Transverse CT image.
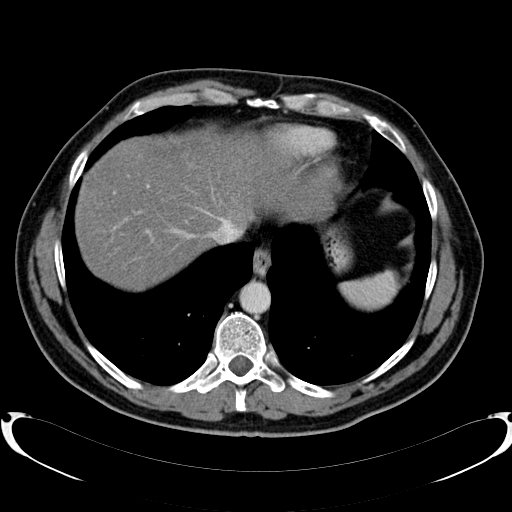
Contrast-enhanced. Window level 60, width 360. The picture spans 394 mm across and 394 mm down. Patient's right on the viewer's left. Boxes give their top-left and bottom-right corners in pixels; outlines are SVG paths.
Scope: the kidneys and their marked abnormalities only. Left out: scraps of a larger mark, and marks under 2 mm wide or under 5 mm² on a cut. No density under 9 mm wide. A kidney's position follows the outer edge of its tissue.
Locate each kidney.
This slice is about 6 cm above the level of the kidneys and shows no kidney.
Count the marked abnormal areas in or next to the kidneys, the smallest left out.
None.